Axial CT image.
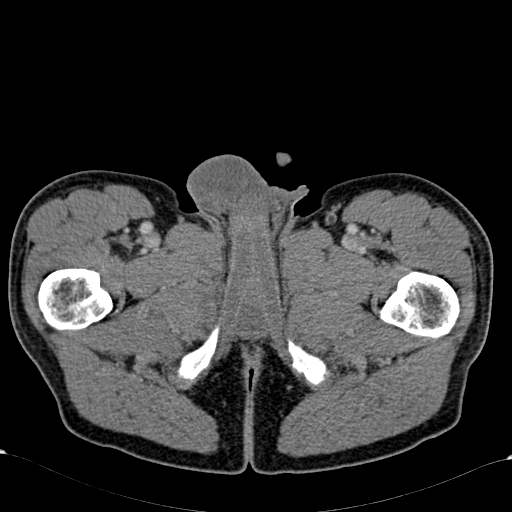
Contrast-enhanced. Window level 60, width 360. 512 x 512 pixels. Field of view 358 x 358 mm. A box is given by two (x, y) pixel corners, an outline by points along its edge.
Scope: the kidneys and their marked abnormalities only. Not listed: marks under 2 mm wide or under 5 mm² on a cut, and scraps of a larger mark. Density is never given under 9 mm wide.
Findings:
This slice is about 24 cm below the level of the kidney and shows no kidney.